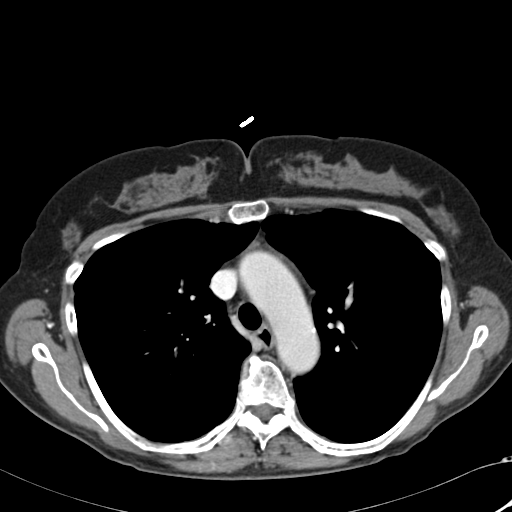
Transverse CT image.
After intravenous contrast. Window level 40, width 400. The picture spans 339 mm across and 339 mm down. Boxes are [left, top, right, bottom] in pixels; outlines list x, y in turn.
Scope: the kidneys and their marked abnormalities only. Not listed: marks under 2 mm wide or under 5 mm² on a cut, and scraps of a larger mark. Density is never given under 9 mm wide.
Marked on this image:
No kidney is on this slice, which lies roughly 18 cm above the level of the kidney.